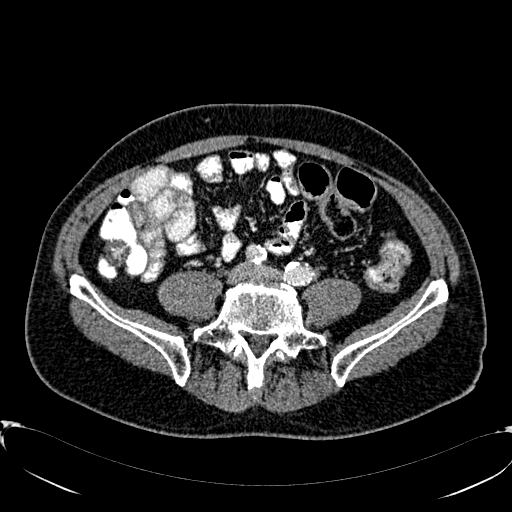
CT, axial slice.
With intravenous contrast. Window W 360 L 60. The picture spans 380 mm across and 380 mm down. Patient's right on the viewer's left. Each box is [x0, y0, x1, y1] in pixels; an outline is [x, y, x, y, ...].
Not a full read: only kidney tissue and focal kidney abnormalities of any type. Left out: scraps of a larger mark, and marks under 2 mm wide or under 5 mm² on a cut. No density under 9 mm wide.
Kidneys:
This slice is about 5 cm below the level of the kidney and shows no kidney.